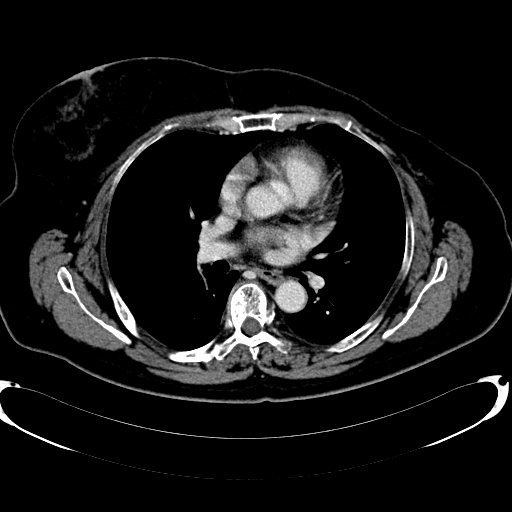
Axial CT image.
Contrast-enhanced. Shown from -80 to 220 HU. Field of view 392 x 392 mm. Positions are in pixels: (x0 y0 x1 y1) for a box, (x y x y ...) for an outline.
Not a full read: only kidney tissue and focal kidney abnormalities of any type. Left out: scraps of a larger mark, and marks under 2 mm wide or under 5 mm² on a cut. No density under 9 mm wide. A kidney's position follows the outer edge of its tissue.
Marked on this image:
No kidney is on this slice, which lies roughly 12 cm above the level of the kidneys.